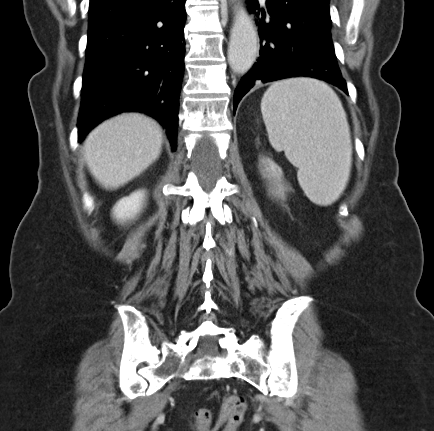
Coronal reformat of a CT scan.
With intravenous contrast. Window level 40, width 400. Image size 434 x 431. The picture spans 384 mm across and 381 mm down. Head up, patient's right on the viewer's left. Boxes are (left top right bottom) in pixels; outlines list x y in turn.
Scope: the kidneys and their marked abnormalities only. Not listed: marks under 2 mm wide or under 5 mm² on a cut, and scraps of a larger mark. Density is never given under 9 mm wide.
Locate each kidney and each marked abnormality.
Right kidney tissue: outline (137 190 145 190 146 192 145 203 137 218 131 222 123 224 114 218 113 208 115 204 121 198 126 197 132 192). Left kidney tissue: outline (261 158 270 160 279 166 281 174 286 182 288 188 288 193 282 198 271 194 270 184 265 181 261 171 261 166 260 165).
No focal abnormality is recorded in either kidney on this cut.